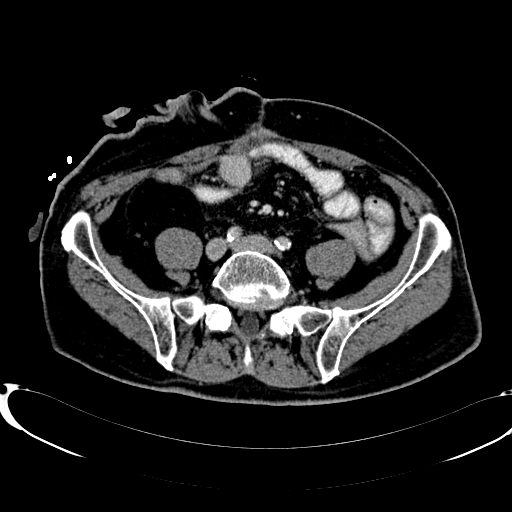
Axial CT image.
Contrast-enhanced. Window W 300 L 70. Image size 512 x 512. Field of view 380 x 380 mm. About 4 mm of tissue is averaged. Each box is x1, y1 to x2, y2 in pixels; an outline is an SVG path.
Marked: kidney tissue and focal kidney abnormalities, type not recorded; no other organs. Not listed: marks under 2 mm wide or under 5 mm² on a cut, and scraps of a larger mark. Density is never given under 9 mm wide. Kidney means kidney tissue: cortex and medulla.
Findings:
This slice is roughly 3 cm below the level of the kidney and shows no kidney.